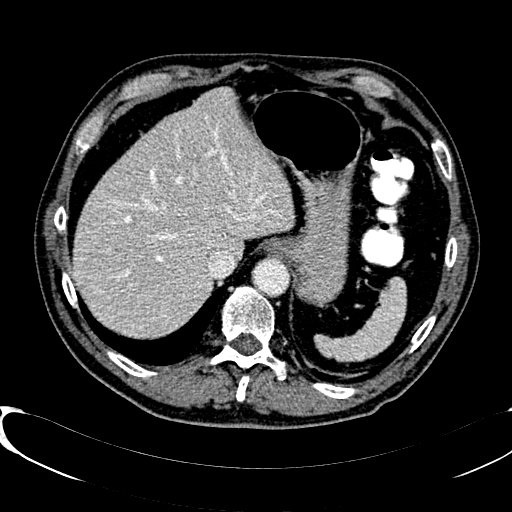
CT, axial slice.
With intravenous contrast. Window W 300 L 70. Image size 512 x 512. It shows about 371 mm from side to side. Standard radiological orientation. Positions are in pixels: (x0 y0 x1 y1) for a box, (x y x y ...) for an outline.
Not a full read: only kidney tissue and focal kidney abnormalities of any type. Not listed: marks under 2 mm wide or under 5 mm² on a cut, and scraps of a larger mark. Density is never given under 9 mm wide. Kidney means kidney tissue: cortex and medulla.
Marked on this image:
The slice lies above the level of the kidneys, by roughly 4 cm; no kidney tissue is cut.